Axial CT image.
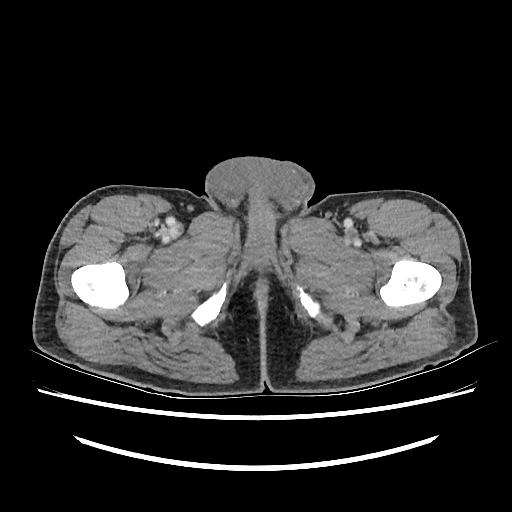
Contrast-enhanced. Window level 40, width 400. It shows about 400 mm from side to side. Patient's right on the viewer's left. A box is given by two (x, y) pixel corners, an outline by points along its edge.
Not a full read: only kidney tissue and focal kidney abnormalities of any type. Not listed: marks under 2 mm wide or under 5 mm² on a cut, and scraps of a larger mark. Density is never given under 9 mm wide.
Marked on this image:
This slice is about 24 cm below the level of the kidneys and shows no kidney.